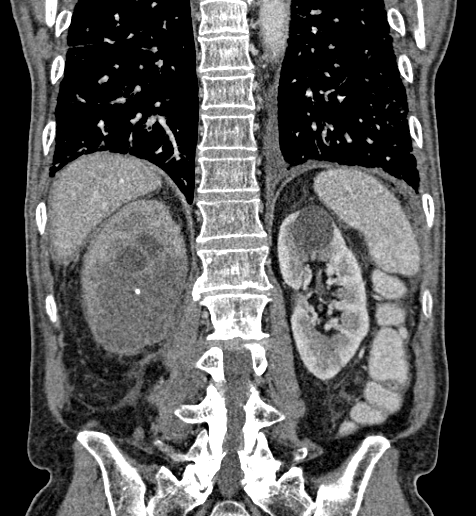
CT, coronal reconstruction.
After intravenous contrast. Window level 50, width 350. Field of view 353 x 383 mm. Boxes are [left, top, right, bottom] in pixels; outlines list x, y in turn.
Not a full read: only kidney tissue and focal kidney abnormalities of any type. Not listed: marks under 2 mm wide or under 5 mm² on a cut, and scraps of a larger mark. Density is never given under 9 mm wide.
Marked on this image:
Right kidney tissue: in two parts, outline [144, 200, 155, 201, 163, 204, 167, 208, 164, 214, 176, 225, 179, 231, 183, 242, 183, 246, 186, 249, 185, 253, 188, 259, 188, 264, 186, 265, 183, 261, 174, 258, 166, 258, 163, 261, 152, 262, 154, 257, 161, 255, 163, 252, 155, 242, 150, 240, 140, 239, 135, 241, 131, 247, 120, 249, 115, 254, 115, 259, 117, 262, 121, 263, 125, 268, 101, 271, 96, 272, 94, 274, 97, 289, 92, 296, 92, 302, 96, 307, 99, 315, 97, 333, 88, 321, 89, 315, 84, 304, 85, 293, 84, 286, 81, 283, 83, 272, 83, 261, 89, 251, 91, 244, 98, 236, 102, 228, 123, 207, 136, 201] and outline [96, 336, 101, 337, 101, 339, 104, 343, 111, 344, 116, 347, 128, 346, 138, 340, 152, 340, 157, 338, 160, 338, 160, 340, 155, 344, 151, 344, 146, 347, 141, 348, 140, 349, 142, 352, 118, 353, 102, 346, 100, 341]. Left kidney tissue: outline [299, 210, 300, 211, 293, 225, 293, 235, 289, 240, 294, 246, 297, 249, 306, 253, 309, 253, 315, 249, 329, 246, 335, 235, 333, 225, 334, 220, 352, 254, 356, 258, 360, 267, 361, 274, 365, 281, 367, 313, 369, 315, 369, 330, 350, 362, 345, 367, 340, 365, 339, 366, 342, 370, 330, 381, 320, 381, 307, 369, 301, 359, 292, 333, 292, 312, 297, 300, 300, 297, 304, 297, 312, 307, 312, 313, 316, 316, 316, 319, 318, 321, 315, 327, 315, 329, 325, 338, 332, 338, 335, 335, 336, 330, 326, 329, 326, 324, 329, 323, 331, 319, 337, 318, 340, 315, 340, 313, 334, 307, 334, 301, 339, 298, 339, 287, 337, 284, 334, 283, 326, 283, 328, 279, 334, 278, 336, 276, 333, 274, 326, 274, 326, 261, 324, 259, 316, 257, 307, 258, 307, 263, 312, 268, 313, 275, 309, 281, 308, 286, 305, 289, 293, 290, 284, 283, 279, 260, 277, 239, 283, 220, 287, 216].
85 x 70 mm abnormality of the right kidney, outline [167, 257, 180, 259, 186, 262, 187, 266, 187, 274, 183, 282, 183, 291, 180, 296, 180, 303, 176, 310, 179, 319, 176, 325, 166, 335, 155, 340, 137, 341, 125, 347, 115, 347, 113, 345, 103, 343, 97, 335, 99, 316, 97, 310, 92, 303, 92, 295, 97, 288, 94, 272, 106, 271, 116, 268, 142, 267, 144, 264, 161, 261]; mean about 30 HU. The left kidney has an abnormality of 37 x 33 mm, upper third, at [288, 204, 336, 254]; average density 5 HU, close to water in density. Abnormality of the left kidney, at [337, 364, 344, 369]; under 5 mm on this cut.
Summary: three marked abnormalities.